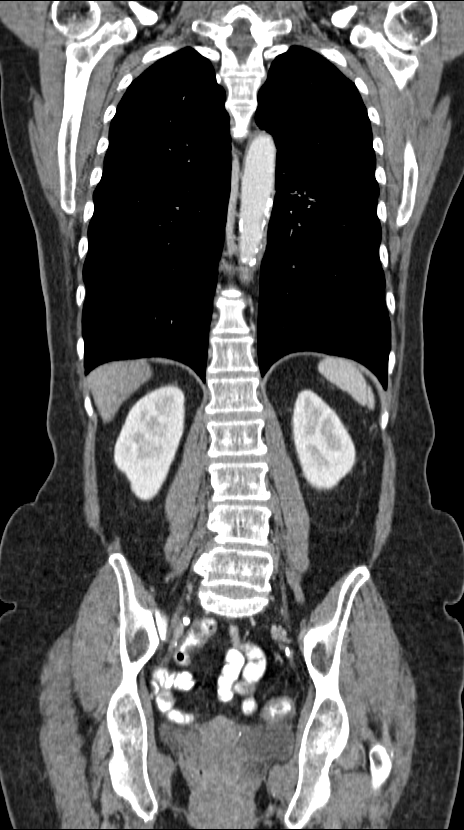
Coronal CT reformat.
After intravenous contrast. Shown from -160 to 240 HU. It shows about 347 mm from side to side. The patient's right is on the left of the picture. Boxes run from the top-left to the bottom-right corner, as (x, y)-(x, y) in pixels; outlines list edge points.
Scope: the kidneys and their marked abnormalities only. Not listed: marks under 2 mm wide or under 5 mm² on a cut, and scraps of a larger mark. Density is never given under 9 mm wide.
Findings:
Right kidney tissue: (112, 383)-(188, 503). Left kidney tissue: (290, 387)-(358, 491).
No abnormality is recorded in the right kidney on this cut.